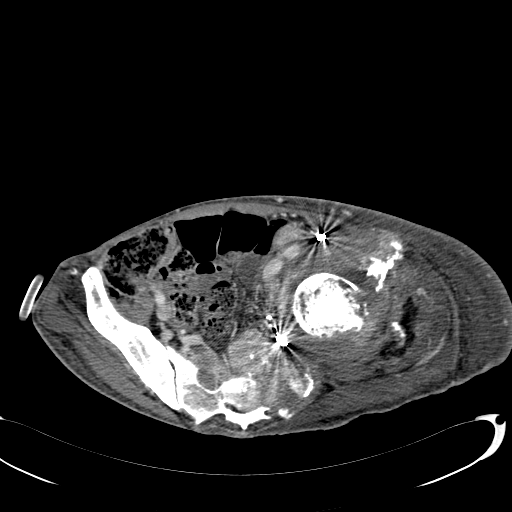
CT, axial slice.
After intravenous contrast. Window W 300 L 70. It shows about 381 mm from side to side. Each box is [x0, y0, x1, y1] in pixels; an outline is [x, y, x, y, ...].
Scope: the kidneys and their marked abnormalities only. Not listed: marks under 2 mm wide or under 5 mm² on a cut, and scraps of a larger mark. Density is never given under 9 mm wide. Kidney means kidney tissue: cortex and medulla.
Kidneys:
This slice is roughly 7 cm below the level of the kidney and shows no kidney.